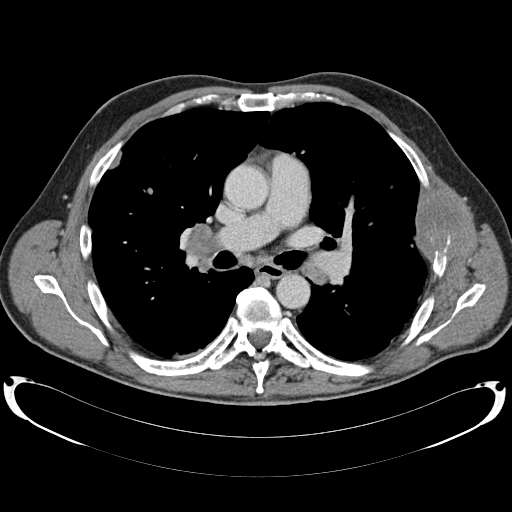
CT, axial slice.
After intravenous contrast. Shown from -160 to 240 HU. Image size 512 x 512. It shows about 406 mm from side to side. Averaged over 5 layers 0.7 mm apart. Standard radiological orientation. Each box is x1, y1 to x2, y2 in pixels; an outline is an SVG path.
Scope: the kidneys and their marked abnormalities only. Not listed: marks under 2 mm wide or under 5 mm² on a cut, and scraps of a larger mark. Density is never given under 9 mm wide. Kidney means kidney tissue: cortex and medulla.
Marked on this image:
The slice lies above the level of the kidneys, by roughly 16 cm; no kidney tissue is cut.